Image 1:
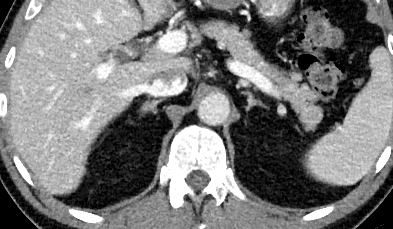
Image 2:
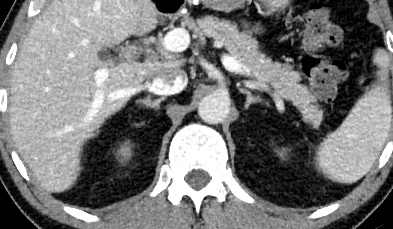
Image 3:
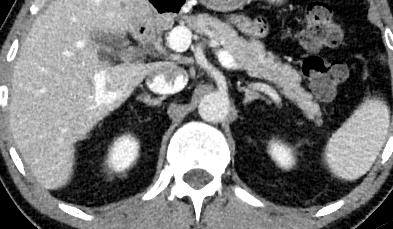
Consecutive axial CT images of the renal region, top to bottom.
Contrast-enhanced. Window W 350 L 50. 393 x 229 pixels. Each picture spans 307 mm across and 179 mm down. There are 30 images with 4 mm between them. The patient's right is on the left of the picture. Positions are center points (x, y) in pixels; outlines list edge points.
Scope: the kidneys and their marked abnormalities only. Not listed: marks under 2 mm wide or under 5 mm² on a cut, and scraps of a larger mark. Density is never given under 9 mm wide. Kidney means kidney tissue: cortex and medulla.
Right kidney: first seen on image 2. Left kidney: first seen on image 3. No abnormality is marked on images 1 to 3.
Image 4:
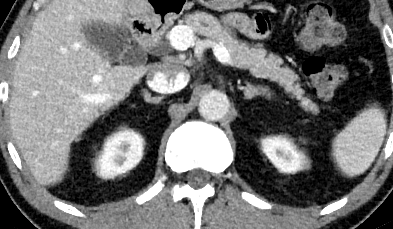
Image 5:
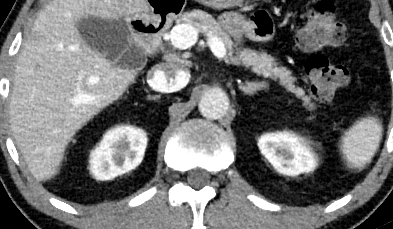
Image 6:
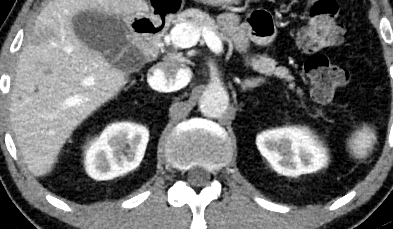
Image 6: right kidney center (117, 151) and left kidney center (292, 152). Images 4 to 6: no abnormality recorded.
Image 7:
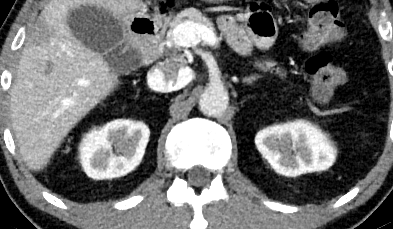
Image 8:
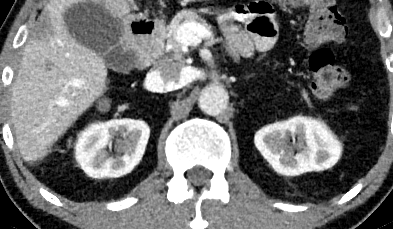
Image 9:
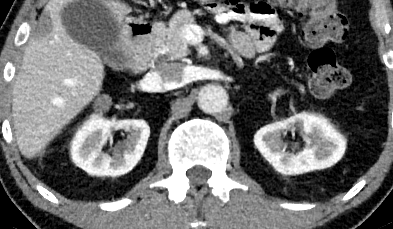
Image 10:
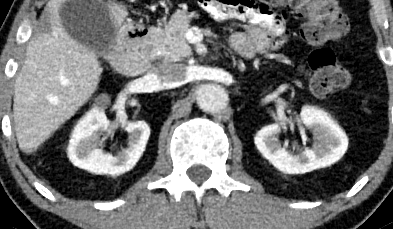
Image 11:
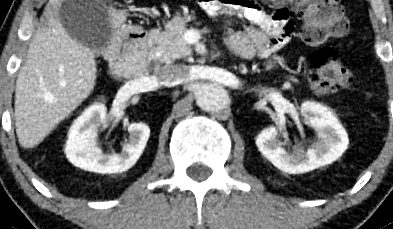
Image 9: right kidney center (110, 145) and left kidney center (300, 143). Abnormality of the right kidney, anterior interpolar region, 17 x 13 mm, seen from image 8 to 11; on image 9 it is at center (102, 103); attenuation near 45 HU, darker than the nearby kidney tissue (about 160 HU).
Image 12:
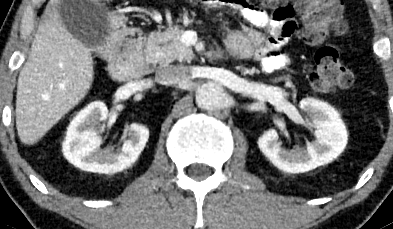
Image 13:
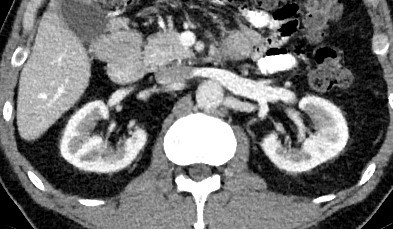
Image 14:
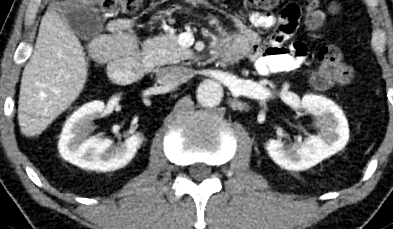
On image 14, right kidney center (101, 136) and left kidney center (307, 133).
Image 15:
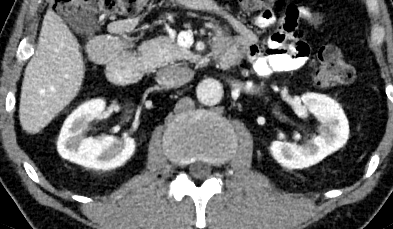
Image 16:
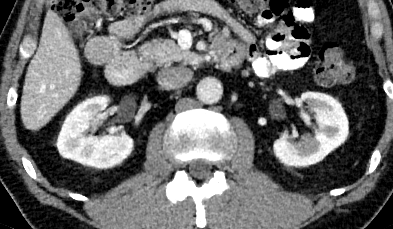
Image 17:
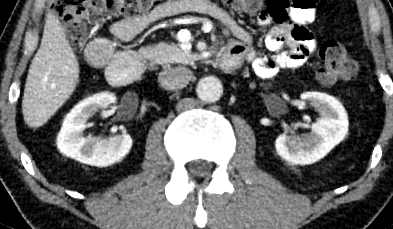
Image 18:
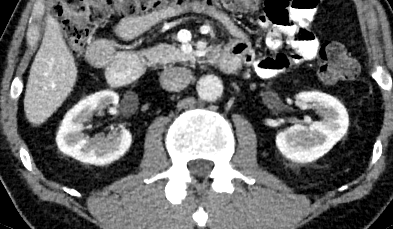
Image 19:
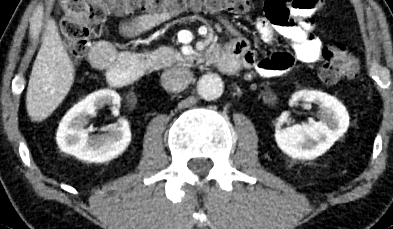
Image 16: right kidney center (95, 133) and left kidney center (311, 129). No abnormality is marked on images 15 to 19.
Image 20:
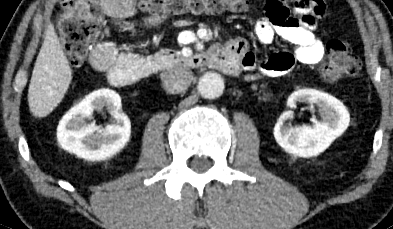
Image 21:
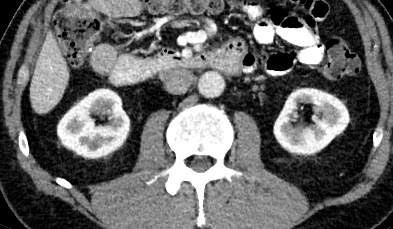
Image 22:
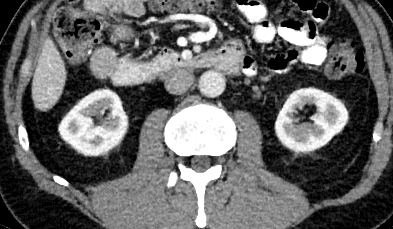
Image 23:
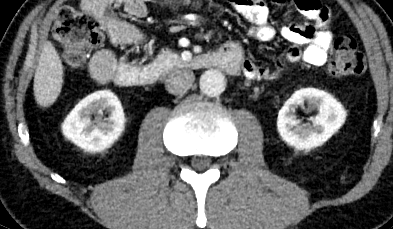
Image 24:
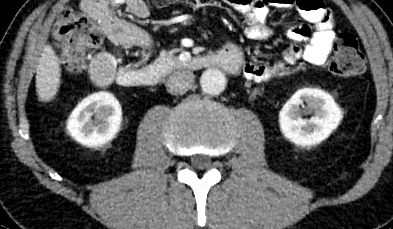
On image 23, right kidney center (94, 121) and left kidney center (312, 119). Images 20 to 24: no abnormality recorded.
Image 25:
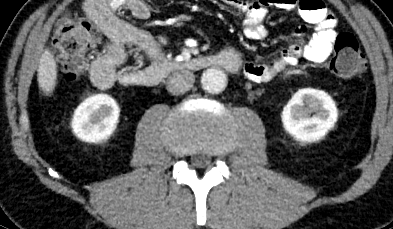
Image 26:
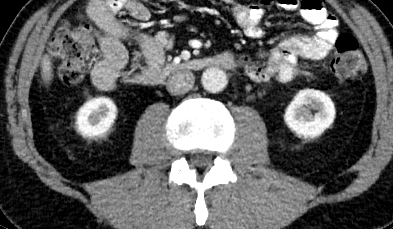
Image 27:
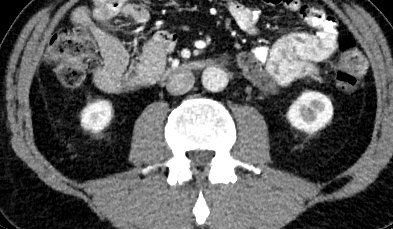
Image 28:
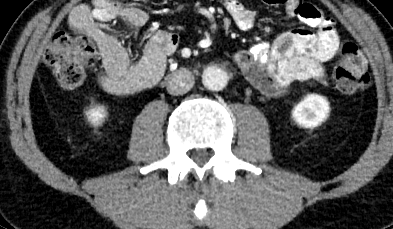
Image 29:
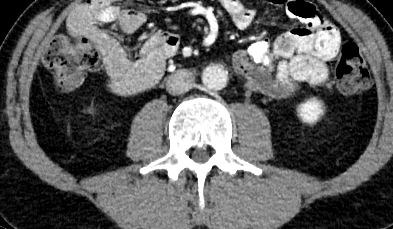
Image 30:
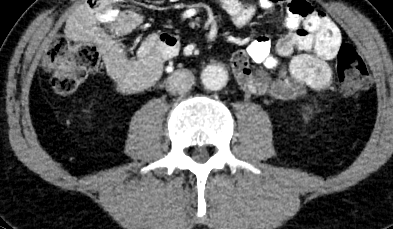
On image 25, right kidney center (95, 118) and left kidney center (310, 115). Images 25 to 30: no abnormality recorded. Right kidney: last seen on image 28. The left kidney ends on image 29.
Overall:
The right kidney measures about 11.5 cm from pole to pole (tissue volume about 170 mL), with one marked abnormality.
The left kidney measures about 12 cm from pole to pole (tissue volume about 170 mL), with no marked abnormalities.